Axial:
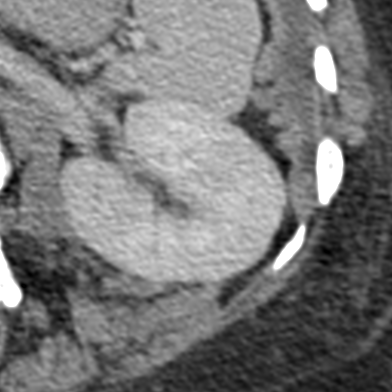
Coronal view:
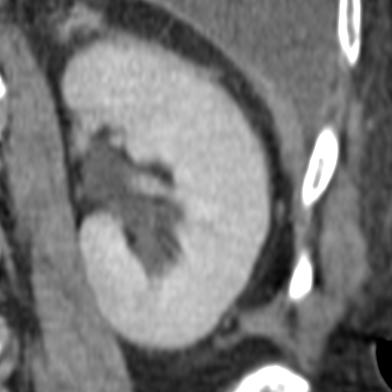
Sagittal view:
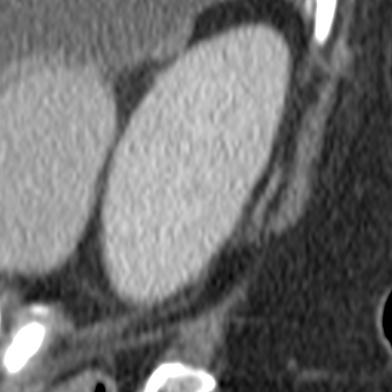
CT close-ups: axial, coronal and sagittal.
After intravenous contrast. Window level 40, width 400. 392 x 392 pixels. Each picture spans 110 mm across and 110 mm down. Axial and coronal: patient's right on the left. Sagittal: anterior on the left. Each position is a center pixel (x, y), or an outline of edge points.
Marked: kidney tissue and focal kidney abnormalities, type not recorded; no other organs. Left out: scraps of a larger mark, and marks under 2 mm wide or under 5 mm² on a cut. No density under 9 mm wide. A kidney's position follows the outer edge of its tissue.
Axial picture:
Left kidney tissue: outline (146, 100) (180, 100) (190, 104) (197, 104) (203, 110) (239, 128) (273, 159) (274, 166) (280, 172) (280, 178) (286, 187) (286, 213) (283, 216) (283, 225) (277, 231) (274, 243) (268, 249) (263, 260) (242, 269) (230, 278) (221, 278) (218, 281) (210, 281) (206, 284) (173, 284) (169, 281) (161, 281) (158, 278) (146, 278) (143, 275) (128, 272) (108, 262) (99, 256) (96, 250) (72, 226) (62, 199) (62, 176) (66, 168) (78, 159) (95, 159) (113, 168) (140, 195) (151, 199) (172, 214) (182, 214) (187, 210) (179, 204) (179, 198) (171, 190) (161, 186) (149, 174) (134, 168) (124, 152) (124, 119) (133, 104).
No focal abnormality is marked in the left kidney on this image.
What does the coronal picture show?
Left kidney tissue: outline (102, 40) (135, 40) (149, 49) (165, 52) (181, 59) (196, 72) (211, 74) (216, 86) (237, 104) (245, 114) (264, 158) (265, 179) (268, 189) (268, 232) (256, 266) (242, 289) (222, 314) (212, 332) (198, 343) (192, 344) (177, 353) (151, 349) (140, 344) (131, 344) (117, 332) (89, 288) (80, 254) (79, 233) (84, 218) (95, 211) (108, 210) (120, 223) (137, 261) (146, 269) (149, 278) (155, 283) (178, 250) (179, 241) (176, 234) (185, 219) (179, 209) (174, 180) (168, 168) (162, 165) (141, 166) (134, 161) (127, 151) (124, 145) (123, 132) (118, 126) (106, 120) (86, 119) (70, 107) (65, 94) (66, 68) (80, 53).
The left kidney shows no marked focal lesion here.
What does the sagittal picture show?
Left kidney tissue: outline (255, 23) (269, 24) (274, 28) (287, 46) (292, 62) (290, 80) (282, 105) (281, 119) (270, 151) (270, 160) (250, 192) (242, 210) (241, 219) (235, 225) (221, 250) (204, 271) (183, 286) (173, 297) (158, 305) (150, 305) (126, 296) (114, 289) (107, 273) (106, 261) (100, 249) (100, 207) (111, 177) (112, 158) (117, 150) (118, 143) (122, 139) (139, 104) (158, 79) (157, 74) (171, 66) (182, 51) (200, 45) (217, 35).
No focal abnormality is marked in the left kidney on this image.